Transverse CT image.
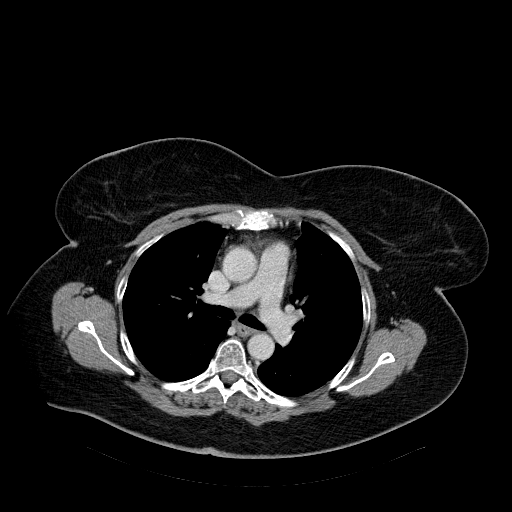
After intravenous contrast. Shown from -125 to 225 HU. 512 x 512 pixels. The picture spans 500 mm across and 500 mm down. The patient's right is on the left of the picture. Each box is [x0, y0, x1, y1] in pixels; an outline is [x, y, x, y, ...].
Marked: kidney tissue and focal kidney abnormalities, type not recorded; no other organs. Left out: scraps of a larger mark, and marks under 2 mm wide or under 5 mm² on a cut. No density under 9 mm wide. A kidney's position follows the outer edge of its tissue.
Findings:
The slice lies above the level of the kidneys, by roughly 16 cm; no kidney tissue is cut.